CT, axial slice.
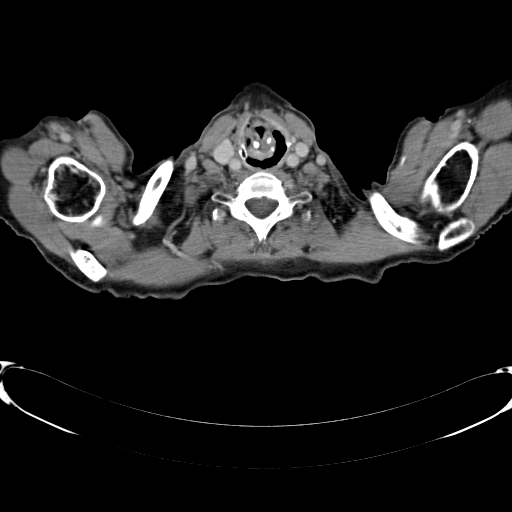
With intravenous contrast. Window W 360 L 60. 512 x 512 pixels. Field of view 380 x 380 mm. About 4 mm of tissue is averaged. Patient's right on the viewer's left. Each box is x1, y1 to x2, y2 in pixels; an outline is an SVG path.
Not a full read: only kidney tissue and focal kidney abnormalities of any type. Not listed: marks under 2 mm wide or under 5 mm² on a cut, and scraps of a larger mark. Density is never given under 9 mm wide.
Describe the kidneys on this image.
No kidney is on this slice, which lies roughly 24 cm above the level of the kidneys.